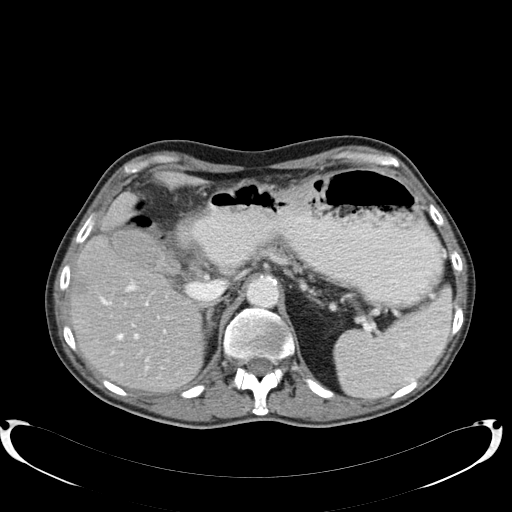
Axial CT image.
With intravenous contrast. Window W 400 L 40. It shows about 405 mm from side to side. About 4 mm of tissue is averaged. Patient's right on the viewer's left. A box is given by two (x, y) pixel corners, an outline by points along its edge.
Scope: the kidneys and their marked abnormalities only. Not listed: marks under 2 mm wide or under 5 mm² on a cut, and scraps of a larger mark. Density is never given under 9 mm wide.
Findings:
The slice lies above the level of the kidney, by less than 3 cm; no kidney tissue is cut.